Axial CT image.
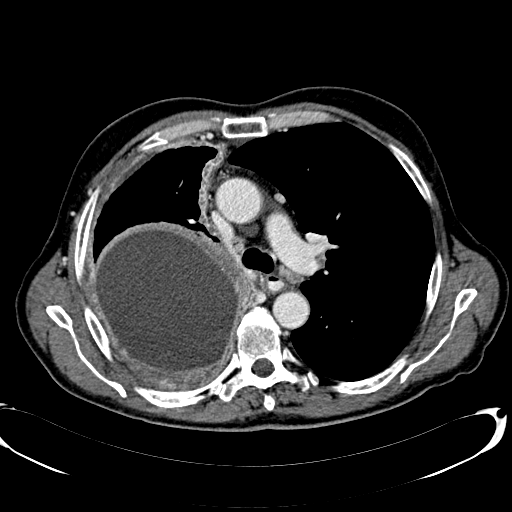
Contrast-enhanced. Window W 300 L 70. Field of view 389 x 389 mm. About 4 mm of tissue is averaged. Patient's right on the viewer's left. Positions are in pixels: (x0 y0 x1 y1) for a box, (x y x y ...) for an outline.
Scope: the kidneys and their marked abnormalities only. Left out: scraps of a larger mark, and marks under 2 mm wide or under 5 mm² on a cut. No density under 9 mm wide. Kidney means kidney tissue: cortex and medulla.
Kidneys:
No kidney is on this slice, which lies about 17 cm above the level of the kidney.